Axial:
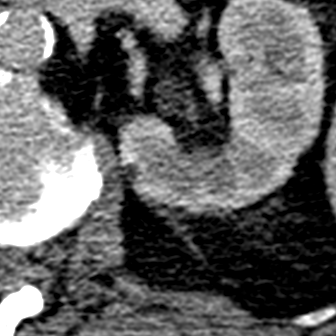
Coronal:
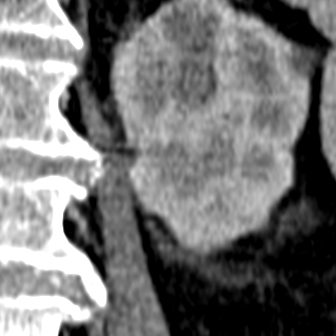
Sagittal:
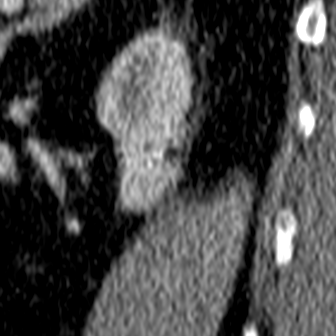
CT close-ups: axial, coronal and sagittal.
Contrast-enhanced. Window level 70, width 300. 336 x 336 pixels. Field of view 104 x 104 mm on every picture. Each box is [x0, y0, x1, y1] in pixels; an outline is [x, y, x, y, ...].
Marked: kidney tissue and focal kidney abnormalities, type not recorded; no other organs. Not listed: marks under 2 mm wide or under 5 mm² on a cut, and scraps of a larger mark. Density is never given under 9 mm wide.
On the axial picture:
Left kidney tissue: outline [230, 0, 292, 0, 318, 26, 321, 41, 325, 48, 325, 69, 328, 73, 328, 82, 325, 86, 325, 114, 321, 116, 318, 131, 308, 150, 297, 164, 294, 174, 288, 177, 275, 193, 251, 205, 240, 205, 236, 208, 214, 208, 197, 213, 185, 213, 173, 208, 164, 201, 141, 193, 134, 186, 132, 182, 136, 178, 139, 170, 135, 165, 126, 165, 122, 162, 120, 129, 123, 124, 129, 124, 132, 117, 160, 117, 172, 125, 175, 132, 175, 141, 186, 146, 211, 146, 216, 143, 223, 143, 229, 137, 230, 108, 227, 104, 229, 99, 227, 82, 234, 68, 234, 65, 231, 62, 226, 62, 220, 54, 218, 47, 218, 26, 220, 19, 225, 14, 227, 3]; the slice crosses its mid portion.
Left renal lesion, at [109, 112, 133, 121]; seen only at its margin on this cut. The left kidney has a lesion of 6 x 5 mm, posteromedial part, at [120, 163, 141, 183].
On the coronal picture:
Left kidney tissue: outline [169, 0, 228, 0, 236, 12, 254, 14, 274, 32, 280, 33, 286, 41, 304, 42, 317, 53, 317, 61, 313, 72, 309, 72, 308, 62, 304, 57, 298, 57, 290, 63, 300, 77, 307, 81, 310, 101, 295, 146, 293, 185, 258, 230, 230, 245, 220, 246, 212, 250, 192, 246, 174, 234, 161, 216, 141, 205, 139, 202, 128, 170, 129, 164, 137, 159, 137, 154, 134, 149, 127, 148, 124, 144, 124, 122, 117, 112, 115, 99, 110, 88, 113, 76, 113, 52, 123, 39, 129, 26, 132, 23, 142, 22, 160, 5].
Left renal lesion, at [121, 146, 140, 164]; smaller than 5 mm in this plane. Lesion of the left kidney, at [287, 53, 311, 81]; only its edge is cut here.
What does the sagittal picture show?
Left kidney tissue: outline [164, 24, 172, 24, 176, 28, 191, 72, 190, 94, 184, 117, 184, 126, 179, 137, 179, 145, 176, 148, 169, 149, 165, 154, 166, 160, 178, 164, 178, 170, 172, 176, 168, 186, 150, 204, 135, 211, 127, 211, 120, 204, 120, 156, 115, 144, 99, 123, 97, 92, 117, 56, 130, 39, 136, 33, 151, 32].
Lesion of the left kidney, posterior part, 6 x 4 mm, at [163, 146, 183, 164].
Axial [120, 163, 141, 183], coronal [121, 146, 140, 164] and sagittal [163, 146, 183, 164] show the same lesion: left kidney, posteromedial part, at the junction of the mid portion and upper pole, 5 x 5 x 4 mm (transverse x AP x craniocaudal).